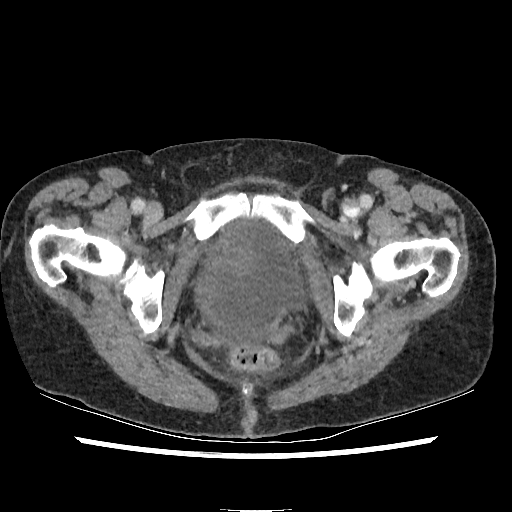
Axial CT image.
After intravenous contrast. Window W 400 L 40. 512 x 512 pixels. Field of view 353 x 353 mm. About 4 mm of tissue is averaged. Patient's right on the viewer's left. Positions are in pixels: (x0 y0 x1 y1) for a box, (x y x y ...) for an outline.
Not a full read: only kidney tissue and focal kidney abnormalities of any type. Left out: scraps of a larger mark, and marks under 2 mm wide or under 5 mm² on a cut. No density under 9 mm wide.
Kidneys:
This slice is roughly 17 cm below the level of the kidneys and shows no kidney.